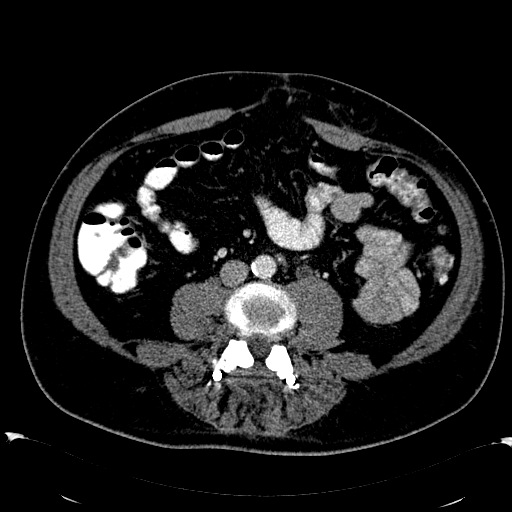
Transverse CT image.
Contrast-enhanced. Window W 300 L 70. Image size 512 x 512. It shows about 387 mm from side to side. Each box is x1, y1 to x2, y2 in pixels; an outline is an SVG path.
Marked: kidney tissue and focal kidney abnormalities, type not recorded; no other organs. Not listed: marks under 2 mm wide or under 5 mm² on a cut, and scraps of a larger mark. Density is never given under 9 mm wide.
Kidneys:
No kidney is on this slice, which lies less than 3 cm below the level of the kidneys.